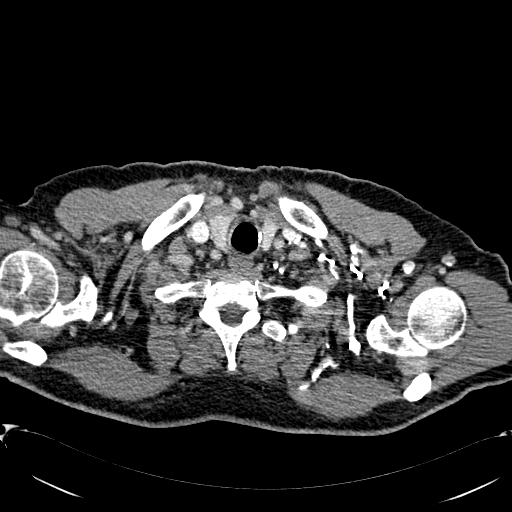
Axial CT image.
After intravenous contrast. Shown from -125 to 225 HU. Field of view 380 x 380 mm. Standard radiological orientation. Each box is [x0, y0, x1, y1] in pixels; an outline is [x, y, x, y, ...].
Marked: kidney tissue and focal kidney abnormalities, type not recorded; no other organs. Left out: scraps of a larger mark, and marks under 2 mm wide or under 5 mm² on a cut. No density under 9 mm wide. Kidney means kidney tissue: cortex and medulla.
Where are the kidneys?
No kidney is on this slice, which lies roughly 28 cm above the level of the kidney.
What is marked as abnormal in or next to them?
None.